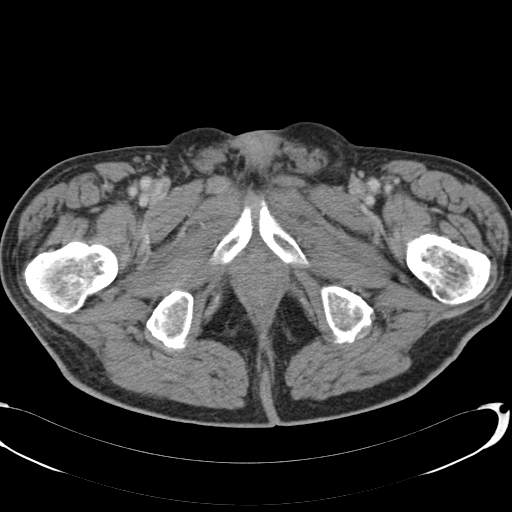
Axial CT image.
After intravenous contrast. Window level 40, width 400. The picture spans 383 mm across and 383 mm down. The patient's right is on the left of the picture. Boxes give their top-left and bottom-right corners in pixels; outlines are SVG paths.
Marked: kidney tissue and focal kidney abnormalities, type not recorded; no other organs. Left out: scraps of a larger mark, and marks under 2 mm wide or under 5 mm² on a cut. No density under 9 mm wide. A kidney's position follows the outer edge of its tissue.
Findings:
No kidney is on this slice, which lies about 15 cm below the level of the kidneys.